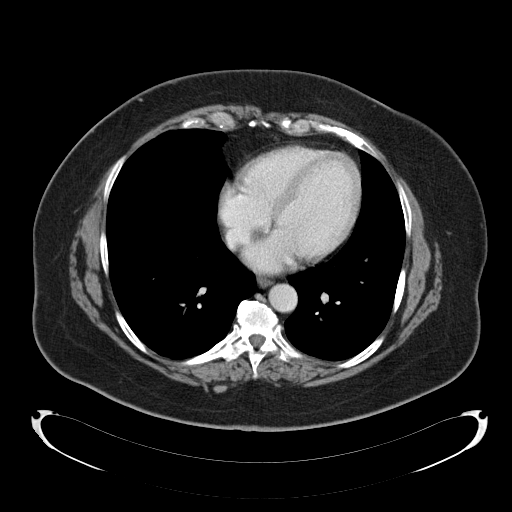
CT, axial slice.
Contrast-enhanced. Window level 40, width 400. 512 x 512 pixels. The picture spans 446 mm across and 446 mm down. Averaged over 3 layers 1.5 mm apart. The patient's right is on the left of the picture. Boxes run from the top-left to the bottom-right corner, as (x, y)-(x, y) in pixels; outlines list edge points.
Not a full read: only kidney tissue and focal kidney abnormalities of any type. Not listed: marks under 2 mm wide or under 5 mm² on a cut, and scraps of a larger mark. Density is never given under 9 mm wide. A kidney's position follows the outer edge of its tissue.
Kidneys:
This slice is roughly 10 cm above the level of the kidneys and shows no kidney.